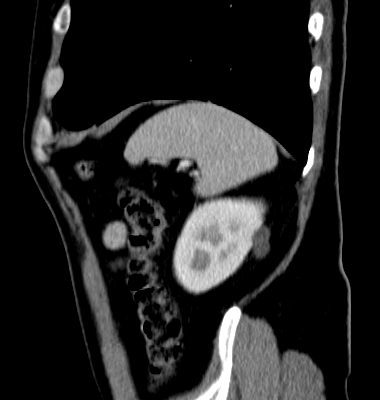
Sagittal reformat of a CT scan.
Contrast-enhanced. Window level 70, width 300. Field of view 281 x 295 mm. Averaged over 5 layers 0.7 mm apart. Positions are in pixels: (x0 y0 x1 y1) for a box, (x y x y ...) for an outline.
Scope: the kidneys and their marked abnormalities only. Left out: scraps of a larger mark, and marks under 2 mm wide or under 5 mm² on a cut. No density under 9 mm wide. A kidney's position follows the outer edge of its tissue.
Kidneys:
Left kidney tissue: outline (218 199 251 199 254 201 261 202 265 206 264 223 254 233 252 237 253 247 236 272 214 288 204 293 194 294 186 291 181 286 175 276 175 271 173 268 173 257 175 249 180 234 184 227 184 224 195 208 203 203).
[{"finding": "abnormality", "kidney": "left", "site": "posterior middle third", "size": "25 x 15 mm", "density": "about 20 HU inside, darker than the nearby kidney tissue (about 145 HU)", "location": "(251 225 271 261)"}]